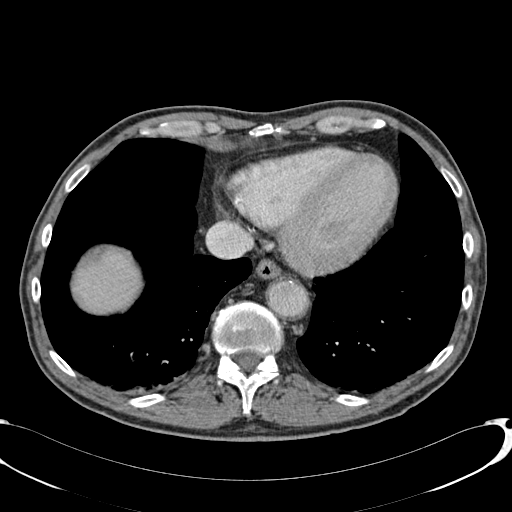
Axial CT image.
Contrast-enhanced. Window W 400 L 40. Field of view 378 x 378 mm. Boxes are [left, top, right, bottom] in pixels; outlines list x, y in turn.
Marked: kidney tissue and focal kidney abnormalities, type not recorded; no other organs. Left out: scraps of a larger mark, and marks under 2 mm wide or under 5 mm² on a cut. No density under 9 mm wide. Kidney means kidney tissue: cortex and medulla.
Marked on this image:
No kidney is on this slice, which lies roughly 6 cm above the level of the kidneys.